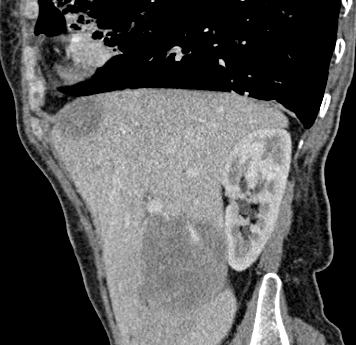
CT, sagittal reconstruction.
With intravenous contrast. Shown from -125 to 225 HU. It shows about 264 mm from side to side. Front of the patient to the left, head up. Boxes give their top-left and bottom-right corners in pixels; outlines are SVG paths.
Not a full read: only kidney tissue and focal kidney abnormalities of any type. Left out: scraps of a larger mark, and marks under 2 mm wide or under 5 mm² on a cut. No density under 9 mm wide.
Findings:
Right kidney tissue: x1=221 y1=127 x2=293 y2=274.